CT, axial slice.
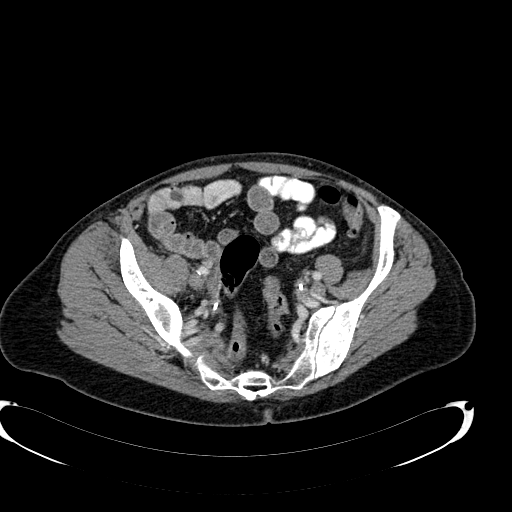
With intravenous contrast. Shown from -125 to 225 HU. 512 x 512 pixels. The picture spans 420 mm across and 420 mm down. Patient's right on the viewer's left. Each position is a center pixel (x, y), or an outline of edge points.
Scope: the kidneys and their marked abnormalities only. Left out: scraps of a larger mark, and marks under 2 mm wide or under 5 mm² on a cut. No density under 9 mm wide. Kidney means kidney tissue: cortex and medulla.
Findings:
The slice lies below the level of the kidneys, by roughly 11 cm; no kidney tissue is cut.